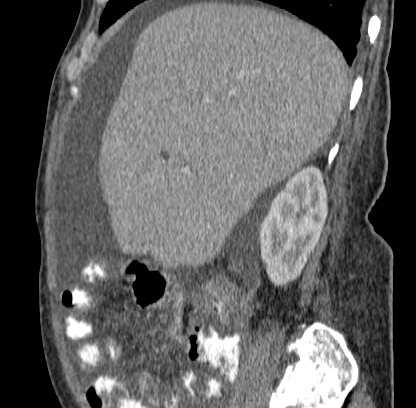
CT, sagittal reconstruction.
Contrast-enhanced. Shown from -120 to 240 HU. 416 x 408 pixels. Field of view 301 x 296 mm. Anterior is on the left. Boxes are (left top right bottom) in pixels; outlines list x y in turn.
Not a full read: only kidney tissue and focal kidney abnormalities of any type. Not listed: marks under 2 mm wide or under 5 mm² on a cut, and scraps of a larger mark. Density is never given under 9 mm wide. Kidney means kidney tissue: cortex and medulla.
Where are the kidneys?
Right kidney (257 164 329 288).
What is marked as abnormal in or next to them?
No focal lesion is recorded in the right kidney on this cut.